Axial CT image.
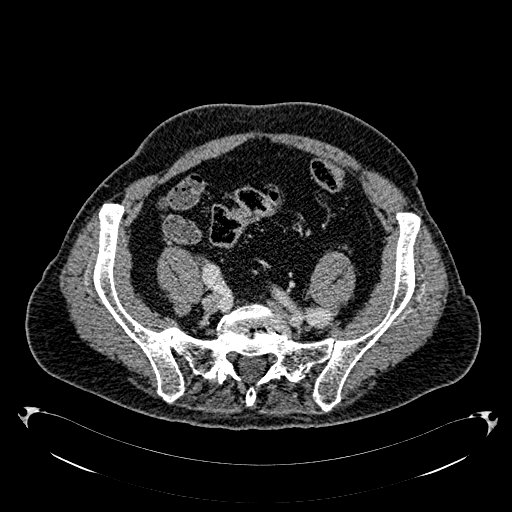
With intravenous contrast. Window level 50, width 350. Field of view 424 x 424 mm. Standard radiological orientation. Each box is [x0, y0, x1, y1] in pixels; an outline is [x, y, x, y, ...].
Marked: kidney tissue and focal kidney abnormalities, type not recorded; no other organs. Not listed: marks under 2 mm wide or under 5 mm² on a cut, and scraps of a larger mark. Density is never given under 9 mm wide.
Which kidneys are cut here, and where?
The slice lies below the level of the kidney, by about 7 cm; no kidney tissue is cut.
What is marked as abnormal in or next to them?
None.